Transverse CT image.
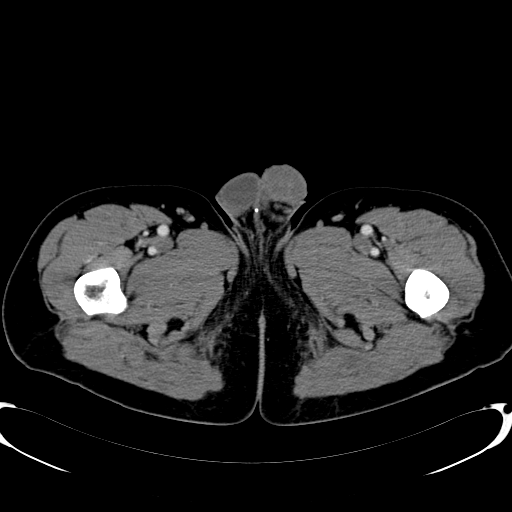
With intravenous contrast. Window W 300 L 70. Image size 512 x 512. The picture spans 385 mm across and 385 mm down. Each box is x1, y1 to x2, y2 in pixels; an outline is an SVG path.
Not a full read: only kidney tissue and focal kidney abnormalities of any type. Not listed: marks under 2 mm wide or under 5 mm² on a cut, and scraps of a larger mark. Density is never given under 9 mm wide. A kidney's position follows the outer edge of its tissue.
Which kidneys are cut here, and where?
The slice lies below the level of the kidneys, by roughly 24 cm; no kidney tissue is cut.
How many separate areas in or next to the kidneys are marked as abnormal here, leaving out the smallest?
None.